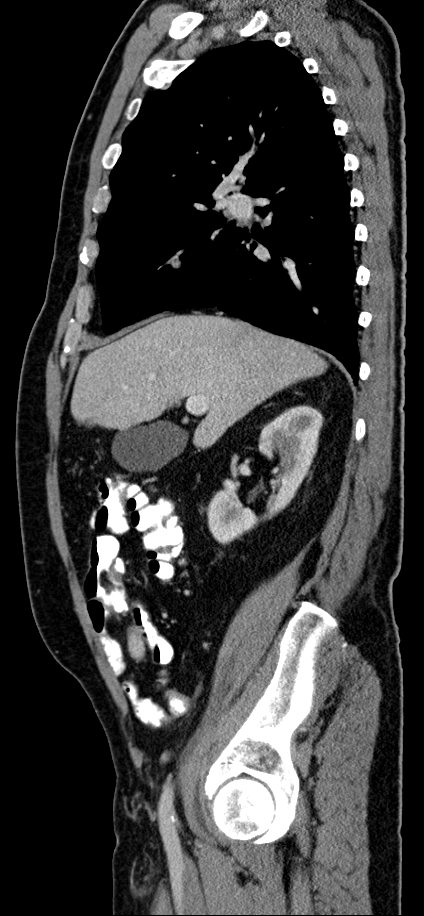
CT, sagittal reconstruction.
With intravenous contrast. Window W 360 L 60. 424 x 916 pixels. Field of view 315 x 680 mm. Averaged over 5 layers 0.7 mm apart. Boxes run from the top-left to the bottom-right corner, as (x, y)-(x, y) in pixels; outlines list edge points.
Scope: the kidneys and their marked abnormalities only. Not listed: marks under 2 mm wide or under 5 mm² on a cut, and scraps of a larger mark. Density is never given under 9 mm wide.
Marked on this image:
Right kidney tissue: in two parts, outline (221, 491) (230, 491) (236, 495) (241, 503) (247, 509) (252, 511) (258, 519) (256, 525) (251, 530) (227, 544) (222, 544) (215, 540) (210, 531) (208, 516) (210, 503) (215, 494) and outline (300, 406) (308, 406) (314, 408) (319, 413) (321, 418) (321, 428) (319, 432) (315, 456) (307, 476) (287, 506) (282, 510) (270, 514) (269, 503) (272, 496) (278, 491) (277, 488) (281, 484) (281, 473) (283, 470) (281, 466) (281, 458) (283, 455) (279, 451) (274, 451) (267, 455) (262, 453) (260, 450) (261, 432) (265, 426) (272, 422) (282, 413) (294, 407).
The right kidney shows no marked lesion here.